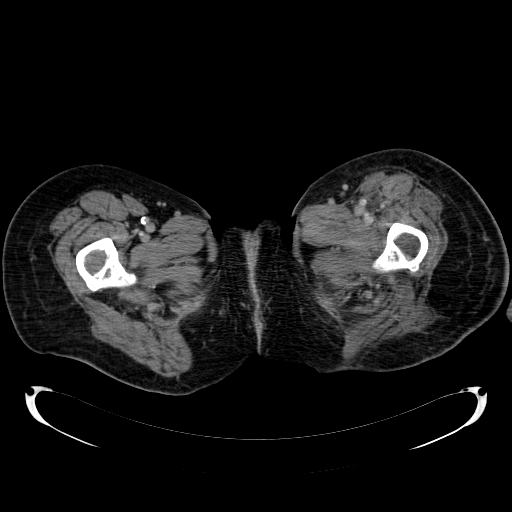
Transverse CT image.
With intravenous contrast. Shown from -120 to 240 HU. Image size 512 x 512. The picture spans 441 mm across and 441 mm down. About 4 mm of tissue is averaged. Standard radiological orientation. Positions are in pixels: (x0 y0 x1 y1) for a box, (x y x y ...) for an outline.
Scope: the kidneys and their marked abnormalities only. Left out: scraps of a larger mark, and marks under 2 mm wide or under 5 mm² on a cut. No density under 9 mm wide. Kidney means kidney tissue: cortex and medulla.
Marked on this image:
This slice is roughly 19 cm below the level of the kidneys and shows no kidney.